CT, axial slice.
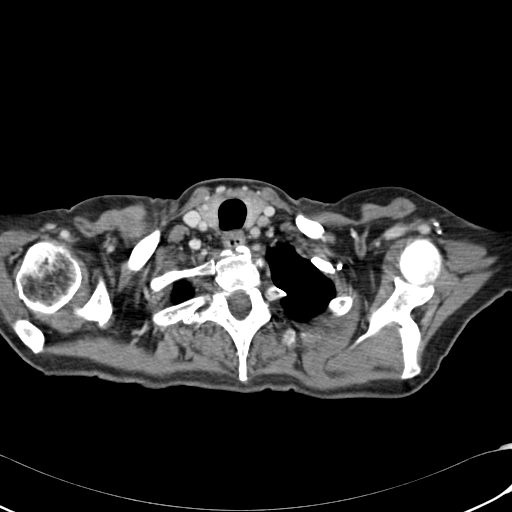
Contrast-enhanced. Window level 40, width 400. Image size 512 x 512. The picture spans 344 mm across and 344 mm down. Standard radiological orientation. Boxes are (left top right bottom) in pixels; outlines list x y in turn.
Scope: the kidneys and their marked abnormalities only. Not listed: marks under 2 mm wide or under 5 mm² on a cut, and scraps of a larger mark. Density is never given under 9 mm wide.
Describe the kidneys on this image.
No kidney is on this slice, which lies roughly 23 cm above the level of the kidneys.